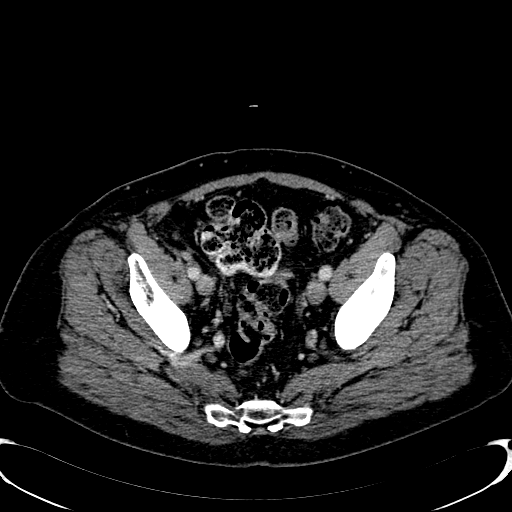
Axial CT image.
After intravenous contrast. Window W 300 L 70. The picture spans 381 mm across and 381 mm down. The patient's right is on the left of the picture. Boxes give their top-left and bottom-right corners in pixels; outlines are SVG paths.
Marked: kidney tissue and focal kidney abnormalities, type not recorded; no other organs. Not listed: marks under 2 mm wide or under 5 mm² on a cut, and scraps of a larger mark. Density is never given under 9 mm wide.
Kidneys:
This slice is roughly 13 cm below the level of the kidneys and shows no kidney.